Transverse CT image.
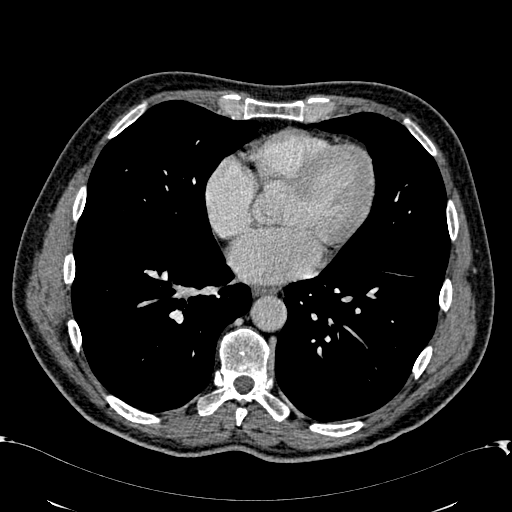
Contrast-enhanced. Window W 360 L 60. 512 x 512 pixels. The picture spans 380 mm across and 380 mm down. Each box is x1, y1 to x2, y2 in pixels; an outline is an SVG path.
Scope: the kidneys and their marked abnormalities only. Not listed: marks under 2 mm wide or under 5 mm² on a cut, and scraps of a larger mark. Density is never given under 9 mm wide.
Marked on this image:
This slice is roughly 8 cm above the level of the kidneys and shows no kidney.